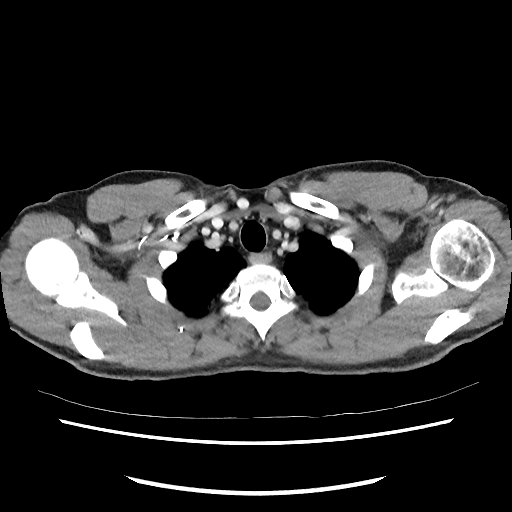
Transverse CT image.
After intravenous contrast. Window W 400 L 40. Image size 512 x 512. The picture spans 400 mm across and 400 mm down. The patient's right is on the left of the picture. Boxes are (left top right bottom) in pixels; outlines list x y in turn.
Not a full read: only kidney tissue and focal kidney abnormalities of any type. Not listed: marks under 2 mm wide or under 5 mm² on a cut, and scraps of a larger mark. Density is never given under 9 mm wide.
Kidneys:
The slice lies above the level of the kidneys, by roughly 27 cm; no kidney tissue is cut.